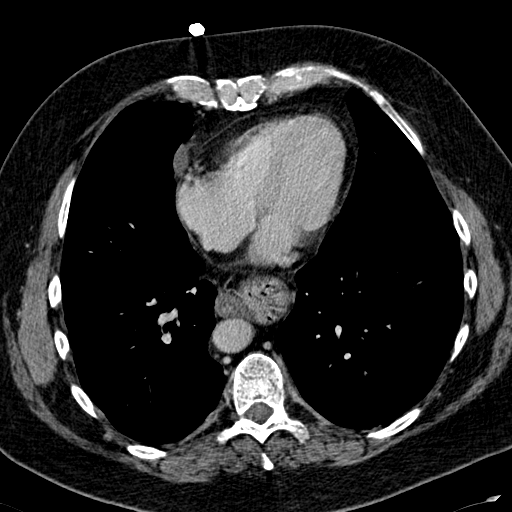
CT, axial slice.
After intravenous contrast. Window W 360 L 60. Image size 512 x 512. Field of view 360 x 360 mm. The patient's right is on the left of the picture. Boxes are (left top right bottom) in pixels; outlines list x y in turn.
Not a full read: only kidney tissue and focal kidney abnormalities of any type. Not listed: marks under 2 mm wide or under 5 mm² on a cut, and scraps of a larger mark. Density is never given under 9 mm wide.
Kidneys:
This slice is roughly 9 cm above the level of the kidneys and shows no kidney.